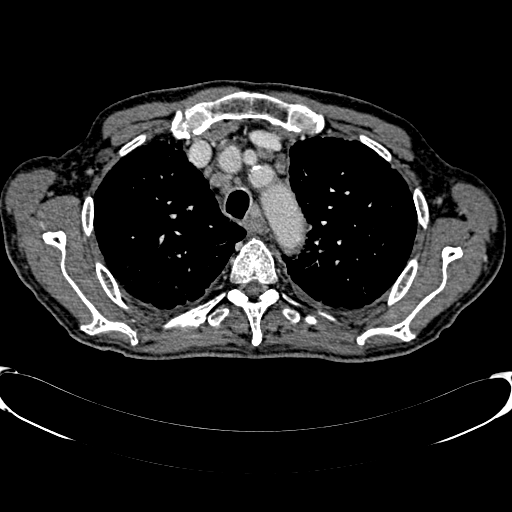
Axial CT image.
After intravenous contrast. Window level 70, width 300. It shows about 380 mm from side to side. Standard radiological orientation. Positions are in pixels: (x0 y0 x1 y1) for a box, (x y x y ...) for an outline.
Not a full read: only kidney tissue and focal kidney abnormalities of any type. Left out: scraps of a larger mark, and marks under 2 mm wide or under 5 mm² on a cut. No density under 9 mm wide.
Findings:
The slice lies above the level of the kidneys, by roughly 21 cm; no kidney tissue is cut.